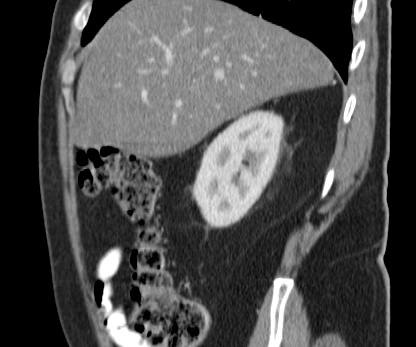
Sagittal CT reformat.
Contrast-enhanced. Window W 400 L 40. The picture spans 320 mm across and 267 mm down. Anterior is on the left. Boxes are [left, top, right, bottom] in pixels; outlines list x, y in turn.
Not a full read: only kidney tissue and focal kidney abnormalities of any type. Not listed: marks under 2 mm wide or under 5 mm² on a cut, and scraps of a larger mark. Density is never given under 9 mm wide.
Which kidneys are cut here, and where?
Right kidney [192, 109, 286, 229].
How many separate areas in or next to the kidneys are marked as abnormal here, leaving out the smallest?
None.
The right kidney shows no marked abnormality here.